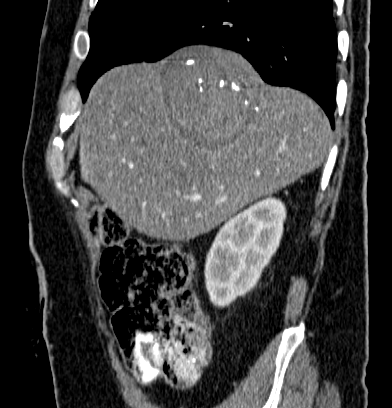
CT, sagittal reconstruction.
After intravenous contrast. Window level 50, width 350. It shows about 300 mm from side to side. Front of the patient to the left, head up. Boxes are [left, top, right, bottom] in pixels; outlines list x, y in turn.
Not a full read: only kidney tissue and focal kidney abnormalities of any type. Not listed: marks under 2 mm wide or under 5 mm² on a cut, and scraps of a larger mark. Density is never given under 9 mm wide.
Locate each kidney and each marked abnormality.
Right kidney tissue: outline [262, 198, 278, 198, 283, 202, 286, 208, 286, 219, 283, 223, 282, 239, 269, 264, 262, 271, 256, 286, 252, 290, 247, 292, 244, 296, 240, 296, 234, 300, 225, 308, 217, 308, 211, 303, 209, 293, 206, 288, 205, 266, 207, 255, 209, 253, 211, 245, 214, 242, 216, 234, 219, 232, 219, 229, 229, 218].
No abnormality is recorded in the right kidney on this cut.